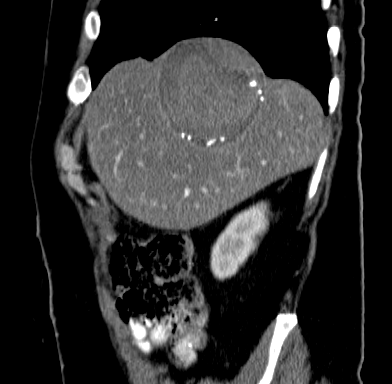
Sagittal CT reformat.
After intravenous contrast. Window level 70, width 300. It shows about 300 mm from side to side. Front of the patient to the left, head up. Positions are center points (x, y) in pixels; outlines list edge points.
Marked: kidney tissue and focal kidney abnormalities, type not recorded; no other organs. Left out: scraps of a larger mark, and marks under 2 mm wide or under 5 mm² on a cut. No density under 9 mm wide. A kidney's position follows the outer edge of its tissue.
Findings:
Right kidney tissue: outline (261, 203) (265, 204) (267, 207) (267, 226) (263, 234) (257, 239) (256, 248) (233, 276) (225, 279) (216, 278) (211, 269) (211, 255) (212, 248) (217, 238) (229, 222) (237, 214) (243, 210).
No focal abnormality is recorded in the right kidney on this cut.